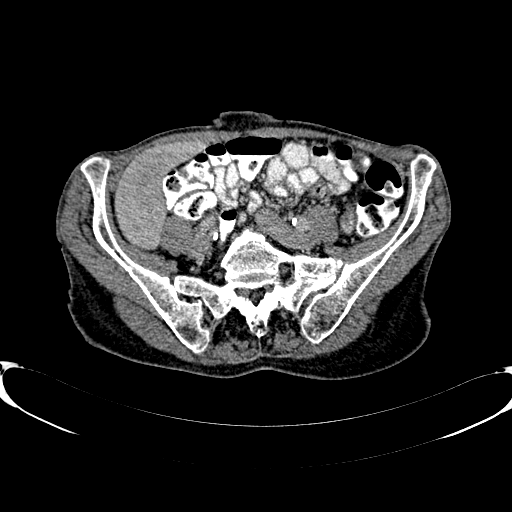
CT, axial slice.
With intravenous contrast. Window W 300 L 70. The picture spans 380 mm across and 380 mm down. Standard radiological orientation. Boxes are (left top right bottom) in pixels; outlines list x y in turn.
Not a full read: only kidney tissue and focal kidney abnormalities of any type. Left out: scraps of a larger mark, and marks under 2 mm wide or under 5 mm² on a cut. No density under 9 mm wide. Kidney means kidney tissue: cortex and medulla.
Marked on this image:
This slice is roughly 5 cm below the level of the kidneys and shows no kidney.